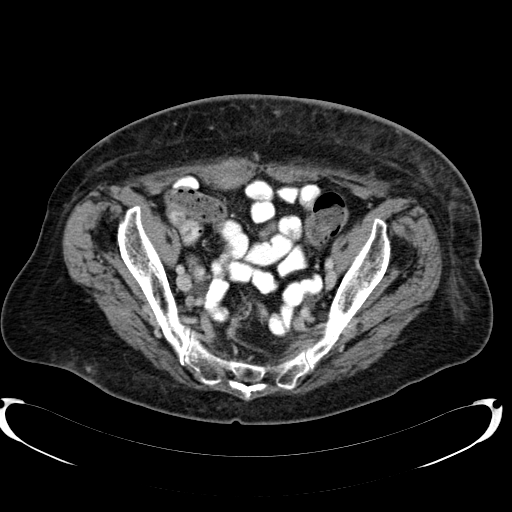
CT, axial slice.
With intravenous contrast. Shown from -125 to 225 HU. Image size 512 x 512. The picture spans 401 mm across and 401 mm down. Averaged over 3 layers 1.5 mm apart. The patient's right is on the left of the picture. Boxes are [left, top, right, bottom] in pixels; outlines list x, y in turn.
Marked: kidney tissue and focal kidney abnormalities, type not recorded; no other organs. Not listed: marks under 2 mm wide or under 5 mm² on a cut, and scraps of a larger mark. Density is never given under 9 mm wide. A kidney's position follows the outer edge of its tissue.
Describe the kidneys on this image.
This slice is about 9 cm below the level of the kidneys and shows no kidney.